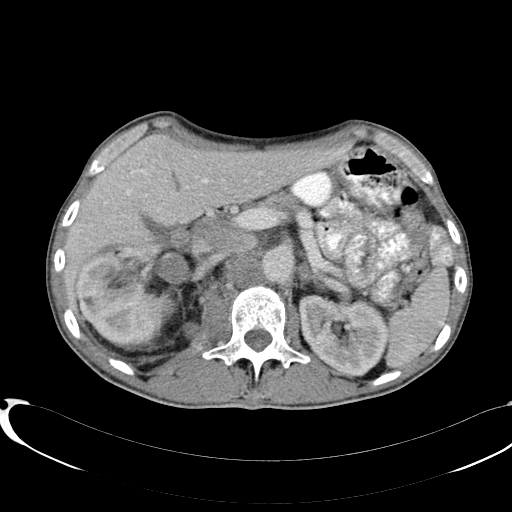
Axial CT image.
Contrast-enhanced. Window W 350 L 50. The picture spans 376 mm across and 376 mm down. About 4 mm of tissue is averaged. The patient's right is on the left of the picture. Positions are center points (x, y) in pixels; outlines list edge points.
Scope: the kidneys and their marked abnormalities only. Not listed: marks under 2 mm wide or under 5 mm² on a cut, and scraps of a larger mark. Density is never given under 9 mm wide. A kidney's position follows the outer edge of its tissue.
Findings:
Right kidney tissue: outline (108, 251) (111, 254) (112, 253) (111, 255) (113, 257) (123, 257) (128, 260) (126, 260) (125, 261) (126, 261) (133, 261) (135, 262) (139, 267) (139, 279) (139, 280) (140, 279) (141, 276) (141, 282) (141, 283) (143, 278) (143, 273) (143, 292) (142, 293) (144, 294) (150, 298) (159, 298) (162, 301) (168, 302) (170, 304) (170, 311) (167, 315) (167, 318) (162, 323) (161, 326) (159, 327) (159, 329) (155, 337) (142, 345) (127, 345) (121, 343) (116, 343) (106, 338) (104, 338) (100, 335) (91, 322) (84, 316) (82, 312) (79, 303) (79, 300) (77, 297) (77, 287) (78, 286) (78, 281) (80, 278) (81, 271) (84, 268) (85, 265) (93, 258). Left kidney tissue: outline (306, 296) (319, 296) (328, 301) (335, 302) (341, 308) (346, 308) (353, 304) (356, 304) (357, 302) (362, 302) (363, 304) (366, 304) (381, 312) (385, 319) (387, 327) (387, 342) (384, 348) (384, 353) (381, 356) (379, 362) (363, 375) (348, 376) (346, 373) (339, 373) (330, 365) (325, 364) (323, 361) (321, 361) (317, 357) (317, 355) (313, 353) (308, 344) (306, 343) (304, 337) (302, 336) (300, 301) (302, 298).
| Finding and side | Description | Size on this cut | Attenuation | Position |
|---|---|---|---|---|
| abnormality, right kidney | lateral part | 7 x 6 mm | - | center (87, 300) |
The left kidney shows no marked abnormality here.